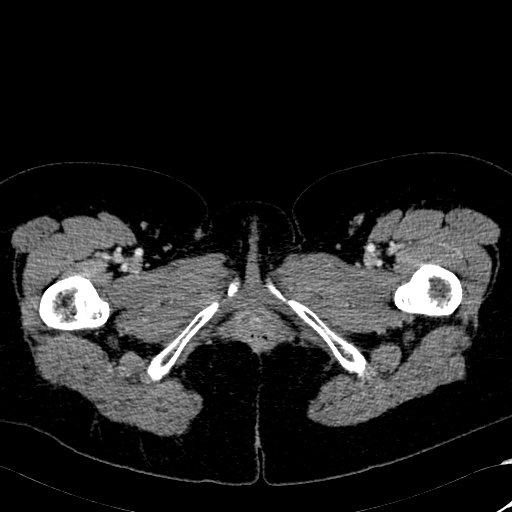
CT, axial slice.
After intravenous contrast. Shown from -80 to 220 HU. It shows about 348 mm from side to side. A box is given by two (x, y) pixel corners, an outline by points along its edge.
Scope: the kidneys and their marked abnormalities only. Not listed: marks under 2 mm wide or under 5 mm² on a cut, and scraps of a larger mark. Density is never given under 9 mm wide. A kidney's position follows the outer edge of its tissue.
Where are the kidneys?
This slice is roughly 19 cm below the level of the kidneys and shows no kidney.
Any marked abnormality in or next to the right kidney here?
No.
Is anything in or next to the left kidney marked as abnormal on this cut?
No.